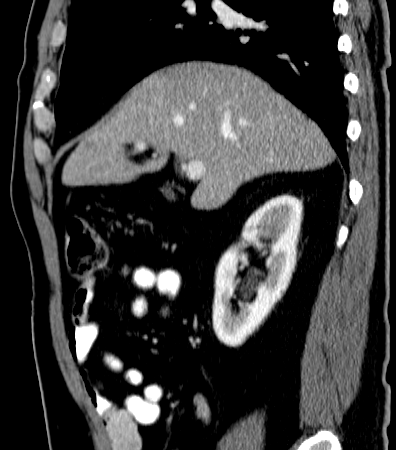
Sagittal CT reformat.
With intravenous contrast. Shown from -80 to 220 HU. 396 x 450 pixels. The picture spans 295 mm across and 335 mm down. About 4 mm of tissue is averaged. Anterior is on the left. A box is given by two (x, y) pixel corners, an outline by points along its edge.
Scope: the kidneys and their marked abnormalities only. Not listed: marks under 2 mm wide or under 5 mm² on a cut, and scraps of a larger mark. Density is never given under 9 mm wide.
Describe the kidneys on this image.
The right renal parenchyma is at (210, 191)-(304, 349).